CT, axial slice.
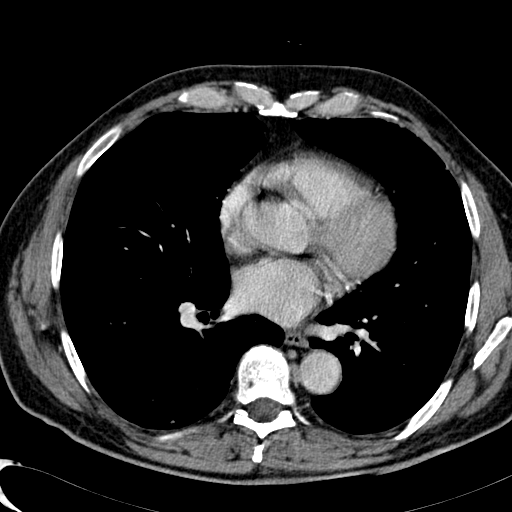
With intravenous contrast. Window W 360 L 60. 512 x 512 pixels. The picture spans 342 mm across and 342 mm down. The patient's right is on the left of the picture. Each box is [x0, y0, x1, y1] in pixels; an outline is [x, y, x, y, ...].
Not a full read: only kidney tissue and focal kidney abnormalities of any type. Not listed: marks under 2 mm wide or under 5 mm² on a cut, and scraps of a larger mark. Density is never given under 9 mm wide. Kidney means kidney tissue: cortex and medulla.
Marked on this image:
This slice is roughly 12 cm above the level of the kidneys and shows no kidney.